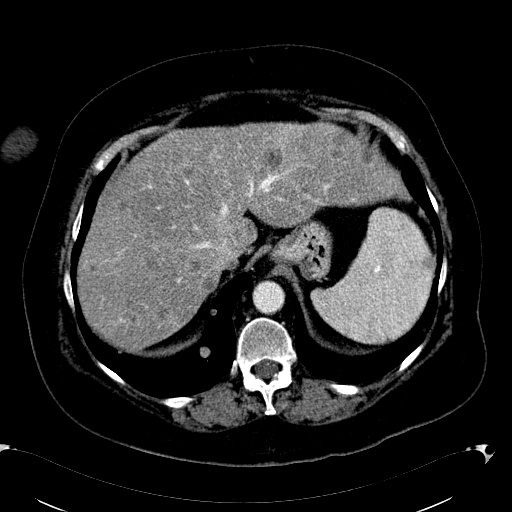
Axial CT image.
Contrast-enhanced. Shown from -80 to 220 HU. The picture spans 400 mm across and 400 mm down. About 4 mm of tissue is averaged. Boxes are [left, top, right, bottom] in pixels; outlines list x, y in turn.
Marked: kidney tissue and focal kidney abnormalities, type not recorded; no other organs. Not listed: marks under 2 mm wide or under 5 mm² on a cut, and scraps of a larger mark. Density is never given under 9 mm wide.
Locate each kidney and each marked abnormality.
No kidney is on this slice, which lies less than 3 cm above the level of the kidneys.